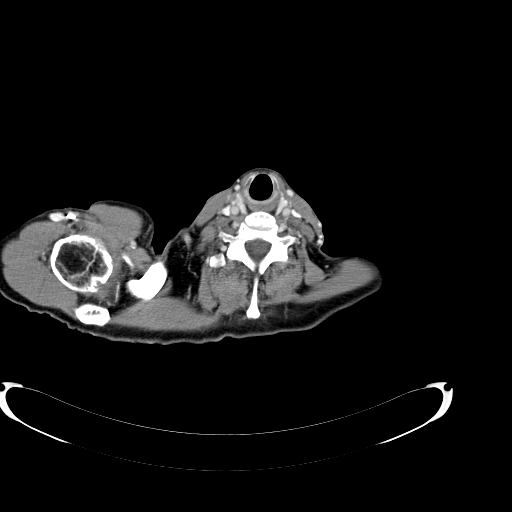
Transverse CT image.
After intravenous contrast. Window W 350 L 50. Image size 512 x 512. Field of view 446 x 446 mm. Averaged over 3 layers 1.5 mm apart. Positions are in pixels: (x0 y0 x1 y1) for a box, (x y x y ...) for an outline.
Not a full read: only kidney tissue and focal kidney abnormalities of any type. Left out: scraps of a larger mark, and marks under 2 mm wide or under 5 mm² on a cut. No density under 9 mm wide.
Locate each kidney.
This slice is about 31 cm above the level of the kidneys and shows no kidney.
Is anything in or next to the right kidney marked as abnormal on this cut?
No.
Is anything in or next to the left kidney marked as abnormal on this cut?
No.